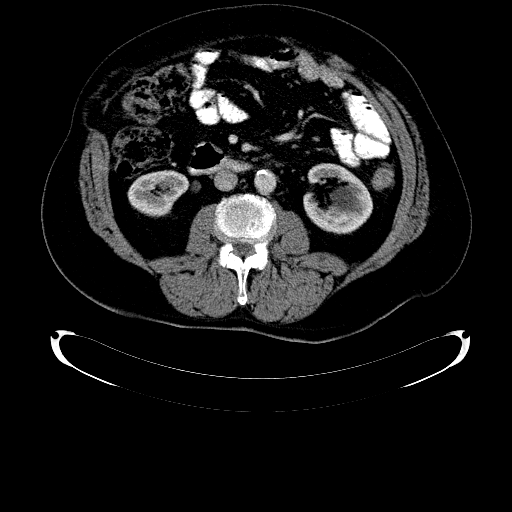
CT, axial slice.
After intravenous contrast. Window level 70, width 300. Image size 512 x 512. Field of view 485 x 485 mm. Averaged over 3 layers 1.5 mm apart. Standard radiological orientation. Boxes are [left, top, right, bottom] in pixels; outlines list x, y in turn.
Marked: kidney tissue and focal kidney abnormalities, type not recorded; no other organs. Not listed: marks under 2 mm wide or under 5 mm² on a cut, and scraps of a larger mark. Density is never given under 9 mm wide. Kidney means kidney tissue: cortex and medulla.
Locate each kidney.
Right kidney tissue: [126, 168, 191, 218], cut through its lower pole. Left kidney tissue: outline [322, 163, 338, 165, 351, 172, 366, 187, 372, 197, 372, 214, 363, 225, 353, 232, 337, 233, 324, 230, 312, 222, 306, 214, 303, 202, 304, 196, 309, 192, 312, 193, 315, 200, 321, 208, 325, 209, 331, 204, 336, 206, 339, 210, 347, 213, 359, 213, 362, 211, 359, 197, 353, 189, 348, 187, 348, 184, 342, 177, 322, 177, 320, 182, 317, 182, 313, 185, 309, 183, 309, 171, 313, 167], cut through its interpolar region.
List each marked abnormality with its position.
Focal abnormality of the left kidney, posterior part, 6 x 4 mm, at [327, 218, 335, 224].
The left kidney has a focal abnormality of 34 x 24 mm, lateral part, at [329, 185, 363, 214]; attenuation near 15 HU, darker than the nearby kidney tissue (about 105 HU).